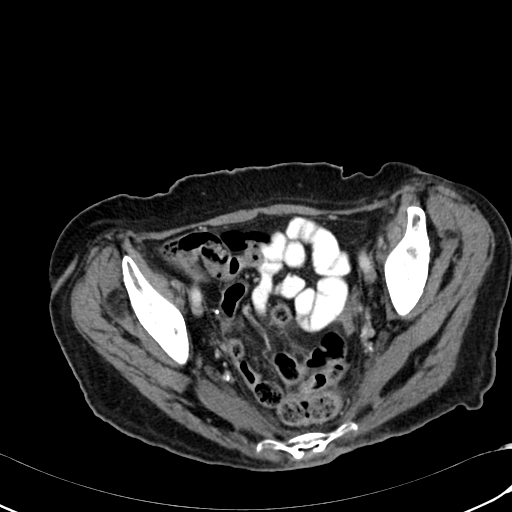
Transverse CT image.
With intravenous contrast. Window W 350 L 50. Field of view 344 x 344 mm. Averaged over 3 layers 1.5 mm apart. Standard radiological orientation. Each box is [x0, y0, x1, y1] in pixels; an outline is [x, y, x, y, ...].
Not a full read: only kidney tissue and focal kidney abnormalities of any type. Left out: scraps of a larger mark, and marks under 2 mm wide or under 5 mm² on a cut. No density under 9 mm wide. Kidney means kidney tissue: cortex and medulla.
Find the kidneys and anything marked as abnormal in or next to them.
This slice is roughly 12 cm below the level of the kidneys and shows no kidney.